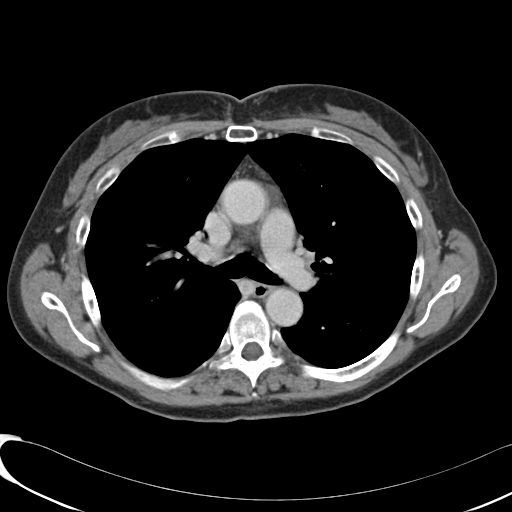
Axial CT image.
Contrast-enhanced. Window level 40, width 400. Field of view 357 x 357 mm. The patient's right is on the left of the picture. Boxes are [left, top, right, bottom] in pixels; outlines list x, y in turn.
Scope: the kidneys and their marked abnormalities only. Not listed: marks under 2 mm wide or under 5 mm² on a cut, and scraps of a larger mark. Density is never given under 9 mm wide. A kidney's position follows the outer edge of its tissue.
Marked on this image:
This slice is roughly 16 cm above the level of the kidneys and shows no kidney.